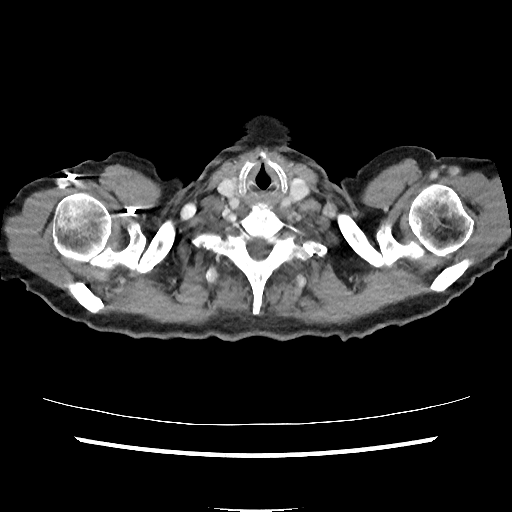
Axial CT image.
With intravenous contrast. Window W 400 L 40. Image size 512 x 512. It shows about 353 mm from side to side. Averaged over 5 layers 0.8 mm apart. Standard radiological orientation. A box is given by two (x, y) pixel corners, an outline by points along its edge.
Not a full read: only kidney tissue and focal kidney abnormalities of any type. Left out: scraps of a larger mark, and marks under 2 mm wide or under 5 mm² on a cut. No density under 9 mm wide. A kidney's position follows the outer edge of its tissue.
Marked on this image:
No kidney is on this slice, which lies roughly 26 cm above the level of the kidneys.